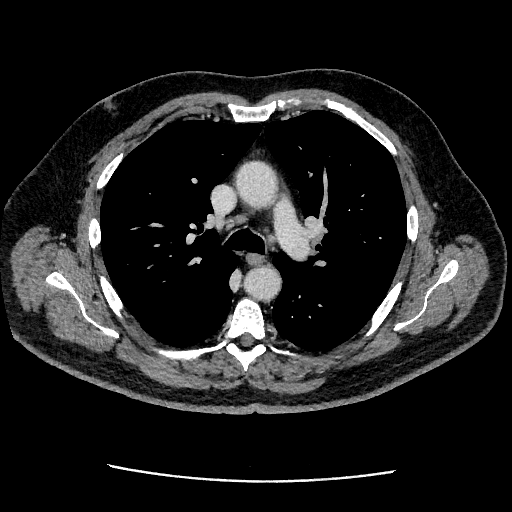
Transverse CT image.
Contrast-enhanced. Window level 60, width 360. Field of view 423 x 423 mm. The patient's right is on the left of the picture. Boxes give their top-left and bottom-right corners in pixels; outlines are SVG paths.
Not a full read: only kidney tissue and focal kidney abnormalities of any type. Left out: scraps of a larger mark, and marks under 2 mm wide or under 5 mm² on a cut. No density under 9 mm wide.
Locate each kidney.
This slice is about 17 cm above the level of the kidneys and shows no kidney.
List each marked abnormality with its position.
None.